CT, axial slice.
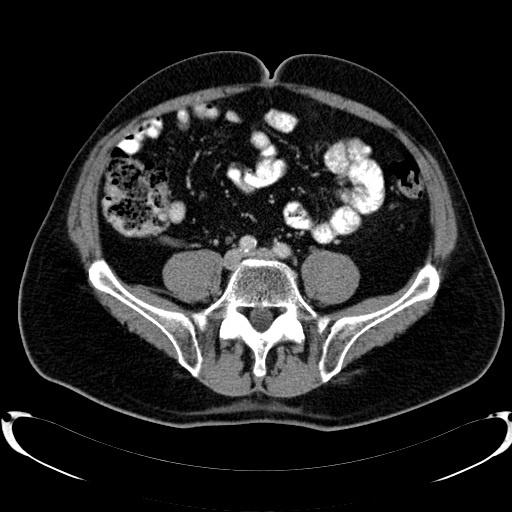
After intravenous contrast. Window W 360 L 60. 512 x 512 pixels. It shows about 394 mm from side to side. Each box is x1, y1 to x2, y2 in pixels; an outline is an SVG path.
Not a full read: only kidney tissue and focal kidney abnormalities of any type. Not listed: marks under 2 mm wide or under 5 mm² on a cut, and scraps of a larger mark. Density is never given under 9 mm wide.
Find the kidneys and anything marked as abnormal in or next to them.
No kidney is on this slice, which lies roughly 5 cm below the level of the kidneys.